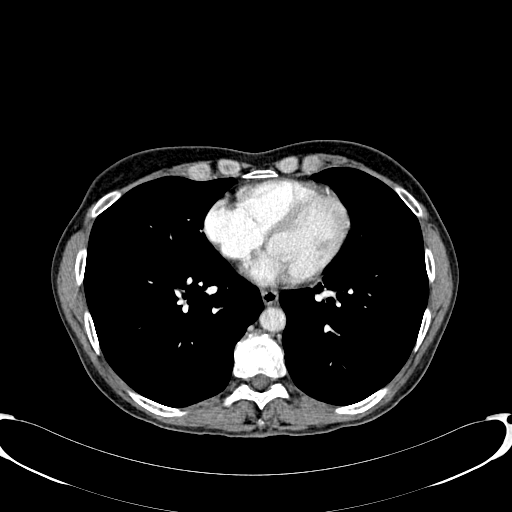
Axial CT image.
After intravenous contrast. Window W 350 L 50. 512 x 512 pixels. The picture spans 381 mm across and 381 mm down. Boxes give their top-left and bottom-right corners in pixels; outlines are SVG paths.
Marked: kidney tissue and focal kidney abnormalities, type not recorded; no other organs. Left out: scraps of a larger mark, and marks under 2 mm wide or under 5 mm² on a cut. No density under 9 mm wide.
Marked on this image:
This slice is about 9 cm above the level of the kidneys and shows no kidney.